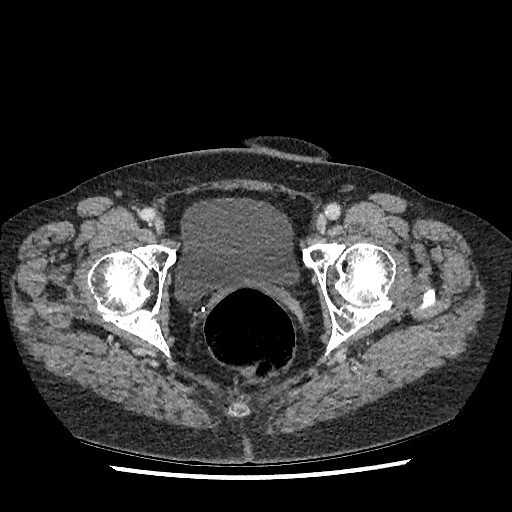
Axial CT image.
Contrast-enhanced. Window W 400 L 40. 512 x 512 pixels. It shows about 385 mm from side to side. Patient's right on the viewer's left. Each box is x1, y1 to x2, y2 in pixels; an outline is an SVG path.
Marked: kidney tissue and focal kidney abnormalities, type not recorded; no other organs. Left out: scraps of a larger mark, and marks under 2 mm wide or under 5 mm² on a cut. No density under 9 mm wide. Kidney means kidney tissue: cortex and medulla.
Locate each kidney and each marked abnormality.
This slice is about 18 cm below the level of the kidneys and shows no kidney.